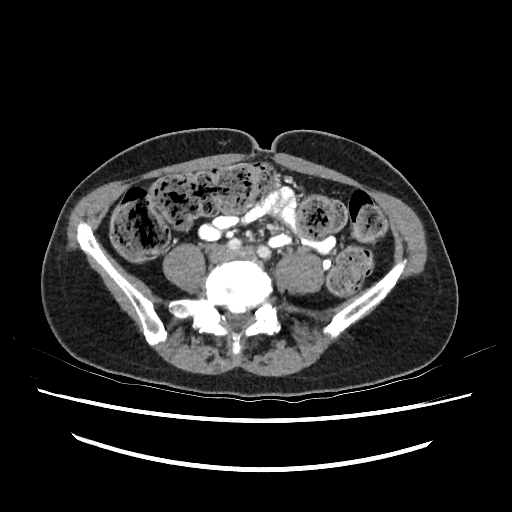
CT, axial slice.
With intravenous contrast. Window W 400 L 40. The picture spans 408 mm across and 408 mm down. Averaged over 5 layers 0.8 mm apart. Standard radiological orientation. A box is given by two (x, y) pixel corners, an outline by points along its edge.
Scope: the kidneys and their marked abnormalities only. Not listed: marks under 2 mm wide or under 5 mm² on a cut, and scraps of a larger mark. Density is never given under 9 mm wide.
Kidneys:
No kidney is on this slice, which lies roughly 4 cm below the level of the kidneys.